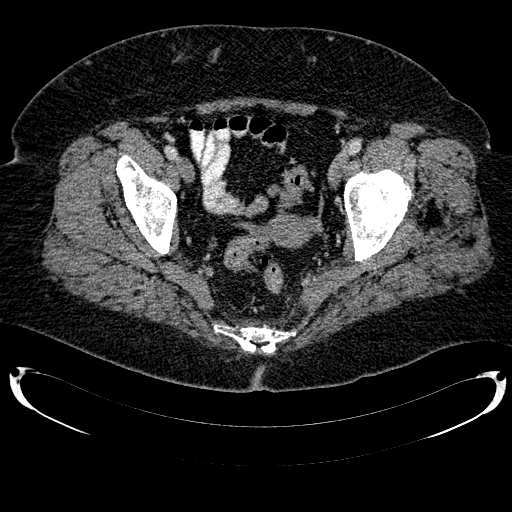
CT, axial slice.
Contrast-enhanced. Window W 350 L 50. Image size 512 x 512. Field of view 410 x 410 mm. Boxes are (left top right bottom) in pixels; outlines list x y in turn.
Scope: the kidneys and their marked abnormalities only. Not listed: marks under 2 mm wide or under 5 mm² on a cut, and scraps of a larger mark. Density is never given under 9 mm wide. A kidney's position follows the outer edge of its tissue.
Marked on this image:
The slice lies below the level of the kidney, by roughly 12 cm; no kidney tissue is cut.